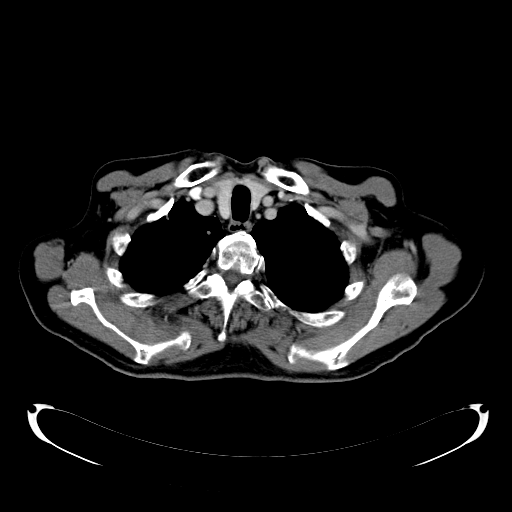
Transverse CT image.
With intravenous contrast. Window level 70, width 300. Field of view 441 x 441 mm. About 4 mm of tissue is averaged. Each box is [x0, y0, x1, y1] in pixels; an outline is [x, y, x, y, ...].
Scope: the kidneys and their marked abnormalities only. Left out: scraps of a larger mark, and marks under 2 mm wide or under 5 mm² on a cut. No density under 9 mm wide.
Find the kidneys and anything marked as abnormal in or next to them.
The slice lies above the level of the kidneys, by about 24 cm; no kidney tissue is cut.